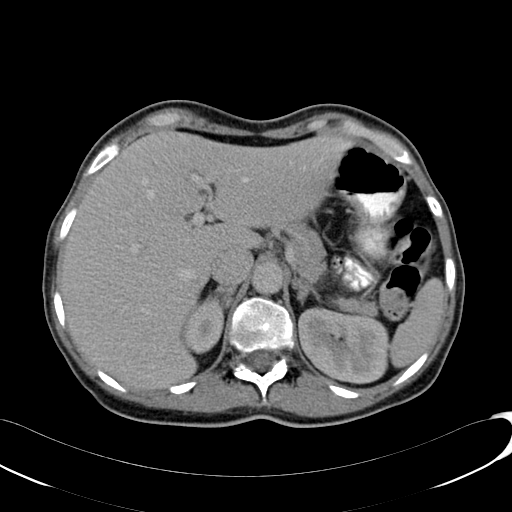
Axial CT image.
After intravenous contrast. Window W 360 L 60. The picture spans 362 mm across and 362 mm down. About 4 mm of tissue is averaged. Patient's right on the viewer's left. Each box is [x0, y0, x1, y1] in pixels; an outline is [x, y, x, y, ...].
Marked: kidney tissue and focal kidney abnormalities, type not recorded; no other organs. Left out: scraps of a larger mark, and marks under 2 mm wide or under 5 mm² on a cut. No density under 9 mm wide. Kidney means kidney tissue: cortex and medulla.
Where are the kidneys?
The right renal parenchyma is at [185, 299, 226, 353]; the slice crosses its upper pole. Left kidney [296, 306, 390, 386].
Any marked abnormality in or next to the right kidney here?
No. No focal abnormality is marked in the right kidney on this image.
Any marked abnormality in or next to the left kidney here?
No. No focal abnormality is marked in the left kidney on this image.